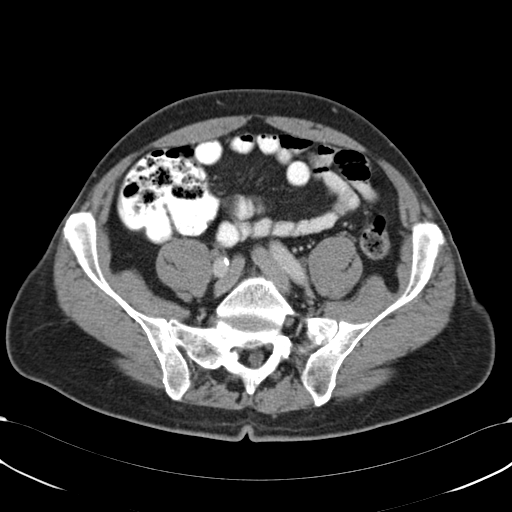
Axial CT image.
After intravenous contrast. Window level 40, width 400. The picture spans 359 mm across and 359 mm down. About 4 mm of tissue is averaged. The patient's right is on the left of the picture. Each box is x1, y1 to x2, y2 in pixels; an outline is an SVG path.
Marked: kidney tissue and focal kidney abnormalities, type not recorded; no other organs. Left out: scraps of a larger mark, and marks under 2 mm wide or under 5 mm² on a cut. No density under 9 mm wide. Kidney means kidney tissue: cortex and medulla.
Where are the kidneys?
The slice lies below the level of the kidneys, by roughly 6 cm; no kidney tissue is cut.
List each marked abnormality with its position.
None.